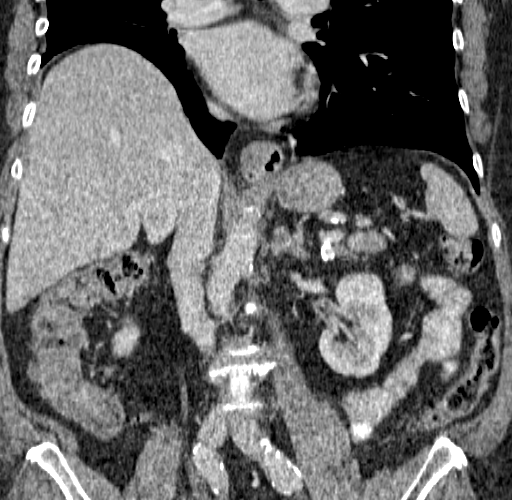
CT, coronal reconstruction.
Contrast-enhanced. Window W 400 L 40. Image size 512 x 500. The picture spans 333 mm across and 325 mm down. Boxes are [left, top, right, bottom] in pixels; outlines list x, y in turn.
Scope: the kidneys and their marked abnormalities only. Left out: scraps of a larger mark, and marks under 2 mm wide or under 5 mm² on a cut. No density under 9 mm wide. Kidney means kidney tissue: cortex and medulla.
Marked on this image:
The right renal parenchyma is at [112, 321, 140, 357]. The left renal parenchyma is at [317, 270, 394, 380].
No lesion is recorded in either kidney on this cut.